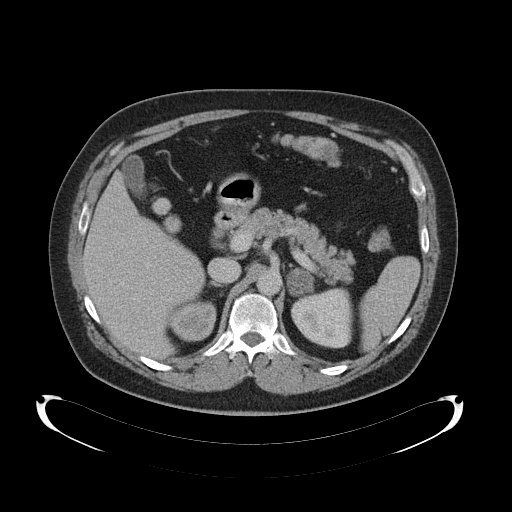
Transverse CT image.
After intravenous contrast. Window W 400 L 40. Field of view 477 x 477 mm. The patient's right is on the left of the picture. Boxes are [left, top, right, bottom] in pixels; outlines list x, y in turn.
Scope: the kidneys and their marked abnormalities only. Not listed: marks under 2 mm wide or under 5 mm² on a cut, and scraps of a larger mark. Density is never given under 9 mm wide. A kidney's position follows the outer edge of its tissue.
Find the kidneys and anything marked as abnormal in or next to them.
The right renal parenchyma is at [167, 301, 217, 342], at the level of its upper pole. Left kidney tissue: [290, 289, 352, 350], at the level of its upper pole.
No focal lesion is recorded in either kidney on this cut.